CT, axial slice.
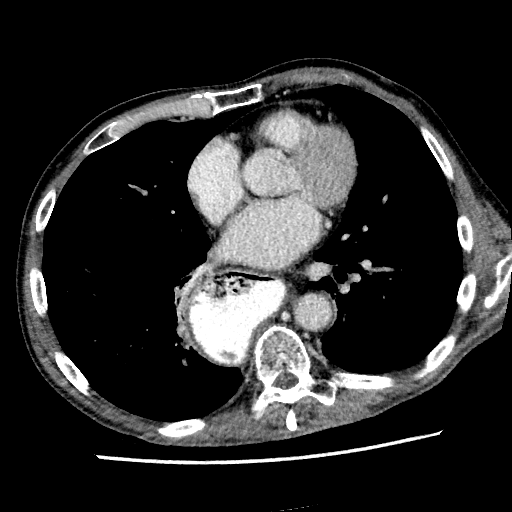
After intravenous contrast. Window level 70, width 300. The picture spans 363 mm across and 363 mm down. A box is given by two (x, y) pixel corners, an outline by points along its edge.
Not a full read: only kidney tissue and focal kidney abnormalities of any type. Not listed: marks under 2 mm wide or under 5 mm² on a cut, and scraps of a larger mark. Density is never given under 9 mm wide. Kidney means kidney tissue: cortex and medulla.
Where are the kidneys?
No kidney is on this slice, which lies about 6 cm above the level of the kidneys.
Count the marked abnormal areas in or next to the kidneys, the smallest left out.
None.